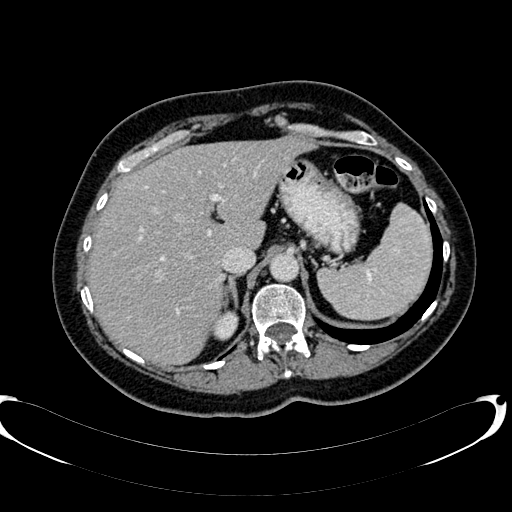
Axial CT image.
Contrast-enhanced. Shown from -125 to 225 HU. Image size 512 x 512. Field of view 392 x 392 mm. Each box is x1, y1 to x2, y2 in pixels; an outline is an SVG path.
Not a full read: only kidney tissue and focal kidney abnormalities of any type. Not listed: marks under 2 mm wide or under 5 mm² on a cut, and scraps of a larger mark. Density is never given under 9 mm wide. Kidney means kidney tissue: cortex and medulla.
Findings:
Right kidney tissue: outline M226 312L235 313V315L238 317V325L236 326L235 332L232 334V336L230 338H228L227 340H219L218 338L214 336L213 327L219 319V317L224 315Z, cut through its upper third. The left kidney is not seen on this cut.
No focal abnormality is marked in the right kidney on this image.